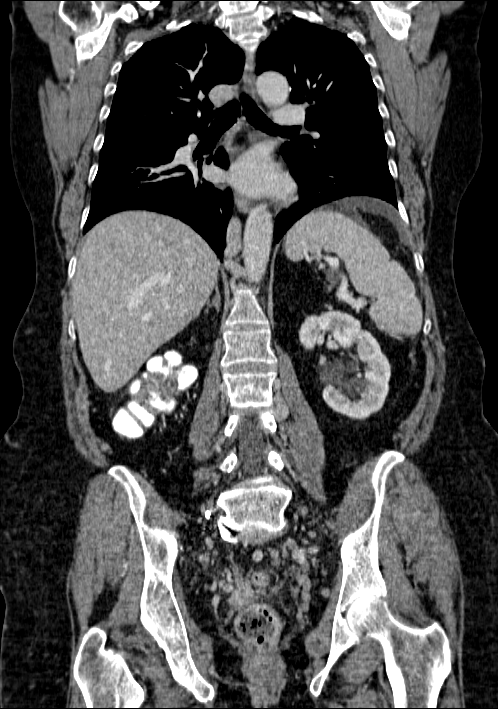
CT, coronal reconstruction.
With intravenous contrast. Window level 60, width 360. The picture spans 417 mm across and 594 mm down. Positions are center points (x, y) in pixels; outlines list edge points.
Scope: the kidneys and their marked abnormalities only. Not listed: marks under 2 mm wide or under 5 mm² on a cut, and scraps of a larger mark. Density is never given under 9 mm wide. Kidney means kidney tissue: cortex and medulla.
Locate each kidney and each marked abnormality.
There is no right kidney. Left kidney tissue: outline (330, 310) (339, 310) (345, 313) (349, 313) (359, 320) (362, 328) (373, 335) (379, 342) (381, 350) (386, 356) (391, 367) (391, 377) (389, 379) (388, 394) (385, 402) (380, 410) (378, 410) (374, 414) (371, 414) (366, 419) (355, 419) (353, 417) (345, 417) (342, 414) (338, 414) (332, 410) (326, 403) (323, 396) (324, 388) (328, 383) (333, 385) (335, 388) (350, 396) (352, 399) (360, 398) (362, 390) (367, 385) (366, 377) (364, 376) (364, 369) (366, 367) (366, 365) (358, 356) (356, 347) (340, 346) (337, 341) (332, 337) (332, 334) (329, 331) (324, 337) (320, 337) (317, 340) (317, 343) (313, 349) (305, 349) (301, 345) (299, 340) (300, 327) (302, 322) (306, 319) (306, 317) (309, 317) (311, 315) (320, 315).
Area marked in the left renal sinus, outline (331, 353) (334, 354) (335, 358) (343, 358) (339, 362) (340, 364) (341, 363) (350, 363) (356, 369) (357, 372) (350, 372) (345, 377) (345, 378) (348, 380) (361, 380) (363, 383) (360, 385) (355, 385) (354, 386) (355, 390) (353, 392) (343, 392) (345, 390) (342, 387) (335, 387) (328, 383) (324, 383) (324, 381) (322, 378) (326, 375) (321, 374) (319, 372) (314, 371) (321, 371) (323, 369) (323, 366) (326, 364) (325, 362) (327, 360) (326, 359) (330, 357); as with every area marked in the sinus, lesion and collecting system are not told apart; mean about 0 HU, lower than the kidney tissue beside it (about 80 HU).
Area marked in the left renal sinus, at center (350, 350); seen only at its margin on this cut.